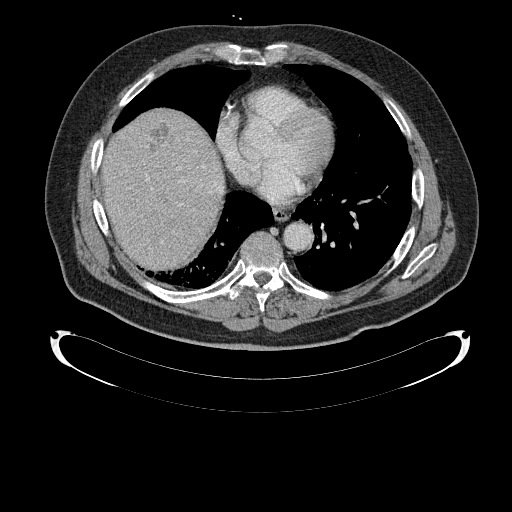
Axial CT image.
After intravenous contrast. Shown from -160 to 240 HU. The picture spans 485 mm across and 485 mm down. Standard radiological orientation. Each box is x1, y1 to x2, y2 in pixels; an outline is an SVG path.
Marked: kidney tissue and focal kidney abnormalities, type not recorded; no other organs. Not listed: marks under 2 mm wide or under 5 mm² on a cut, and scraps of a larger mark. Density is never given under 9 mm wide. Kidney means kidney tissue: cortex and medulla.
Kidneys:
The slice lies above the level of the kidneys, by roughly 10 cm; no kidney tissue is cut.